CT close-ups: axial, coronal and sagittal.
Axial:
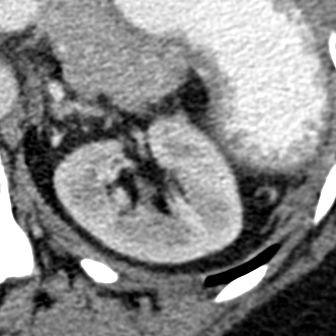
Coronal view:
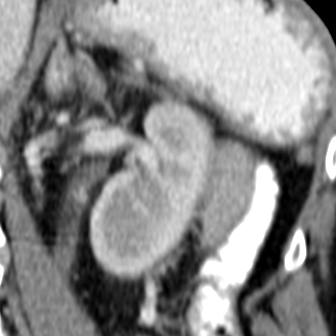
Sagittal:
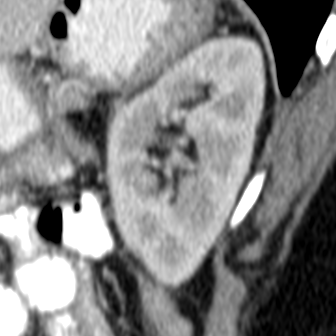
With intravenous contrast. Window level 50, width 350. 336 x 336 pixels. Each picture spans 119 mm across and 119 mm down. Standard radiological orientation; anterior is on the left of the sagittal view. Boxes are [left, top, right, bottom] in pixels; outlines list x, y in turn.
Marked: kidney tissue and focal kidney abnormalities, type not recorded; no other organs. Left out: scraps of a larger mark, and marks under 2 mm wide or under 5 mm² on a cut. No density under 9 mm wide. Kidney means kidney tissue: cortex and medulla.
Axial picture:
The left renal parenchyma is at [52, 119, 246, 267].
The left kidney shows no marked lesion here.
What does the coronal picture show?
The left renal parenchyma is at [87, 101, 213, 280].
No focal abnormality is marked in the left kidney on this image.
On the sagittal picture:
The left renal parenchyma is at [104, 34, 267, 290].
No lesion is recorded in the left kidney on this cut.